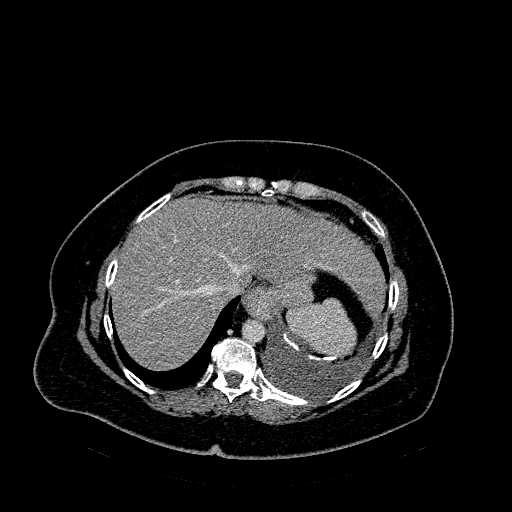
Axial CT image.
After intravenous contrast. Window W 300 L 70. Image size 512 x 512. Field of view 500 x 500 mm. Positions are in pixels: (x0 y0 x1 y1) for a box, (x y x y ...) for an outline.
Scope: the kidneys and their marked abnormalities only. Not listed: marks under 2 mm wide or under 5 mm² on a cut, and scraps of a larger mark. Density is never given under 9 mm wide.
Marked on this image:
This slice is roughly 6 cm above the level of the kidneys and shows no kidney.